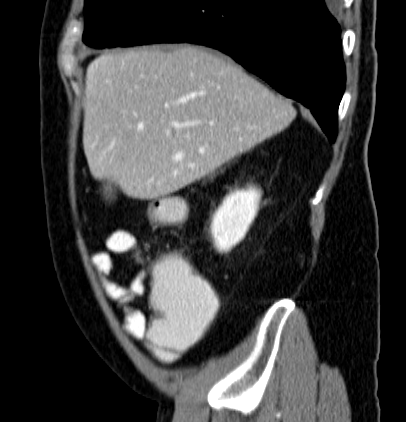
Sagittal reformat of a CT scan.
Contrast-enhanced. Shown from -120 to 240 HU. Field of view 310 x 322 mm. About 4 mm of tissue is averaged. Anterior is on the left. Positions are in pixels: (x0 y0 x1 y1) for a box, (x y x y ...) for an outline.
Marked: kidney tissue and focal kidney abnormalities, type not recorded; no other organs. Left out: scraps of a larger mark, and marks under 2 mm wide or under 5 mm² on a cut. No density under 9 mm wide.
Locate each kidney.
Right kidney tissue: outline (248 188 255 188 260 193 259 205 255 217 251 222 245 236 232 247 226 250 221 250 216 246 212 235 213 216 226 197 232 192 235 192 237 190 246 190).
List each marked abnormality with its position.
None to list on this cut.